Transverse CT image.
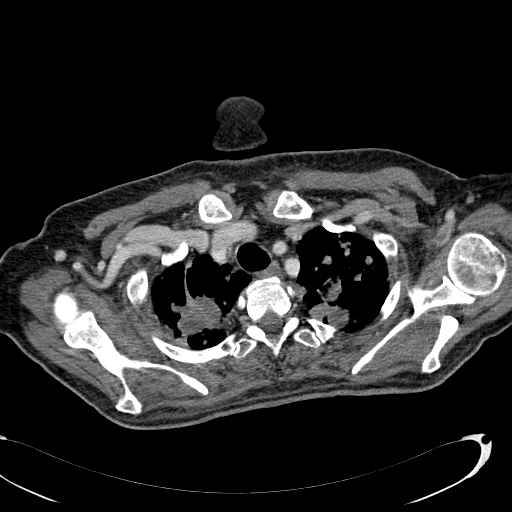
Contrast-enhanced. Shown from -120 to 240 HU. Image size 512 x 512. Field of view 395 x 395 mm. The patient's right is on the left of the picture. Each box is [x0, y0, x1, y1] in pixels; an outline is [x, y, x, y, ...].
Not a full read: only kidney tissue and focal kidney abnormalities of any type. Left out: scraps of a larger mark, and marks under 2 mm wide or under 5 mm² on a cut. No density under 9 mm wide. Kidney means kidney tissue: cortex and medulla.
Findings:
This slice is about 23 cm above the level of the kidneys and shows no kidney.